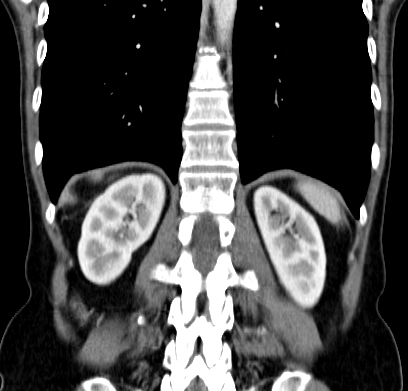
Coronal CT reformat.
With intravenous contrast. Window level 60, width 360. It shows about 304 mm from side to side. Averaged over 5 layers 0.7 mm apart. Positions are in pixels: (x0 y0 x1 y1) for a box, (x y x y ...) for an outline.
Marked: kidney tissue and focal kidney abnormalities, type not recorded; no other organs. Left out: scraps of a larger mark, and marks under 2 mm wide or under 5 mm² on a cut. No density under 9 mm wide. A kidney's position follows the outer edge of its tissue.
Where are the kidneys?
Right kidney tissue: (75 171 167 286). Left kidney tissue: (252 183 328 310).
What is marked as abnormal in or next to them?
No focal abnormality is marked in either kidney on this image.